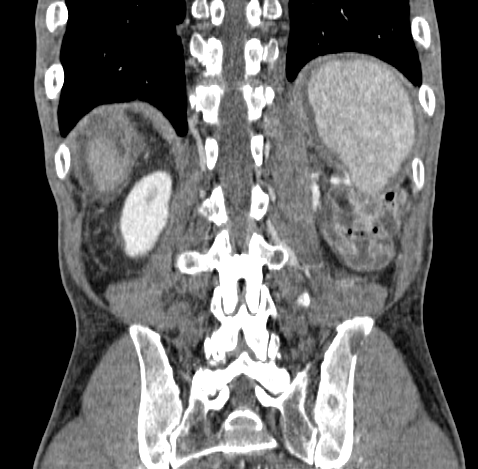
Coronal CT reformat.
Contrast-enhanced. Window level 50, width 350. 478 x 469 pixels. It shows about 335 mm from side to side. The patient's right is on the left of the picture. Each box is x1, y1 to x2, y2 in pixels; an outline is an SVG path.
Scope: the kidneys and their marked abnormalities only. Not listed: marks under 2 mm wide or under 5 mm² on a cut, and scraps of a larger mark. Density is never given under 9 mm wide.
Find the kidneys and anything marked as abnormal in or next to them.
Right kidney tissue: outline M157 171H164L170 176L172 180V190L170 192L169 213L167 216V220L156 243L153 245L149 252L142 257H130L127 254L125 250V245L120 237L119 218L123 206L125 204L126 197L135 184L145 176L151 175Z. The left kidney is not seen on this cut.
No focal abnormality is marked in the right kidney on this image.